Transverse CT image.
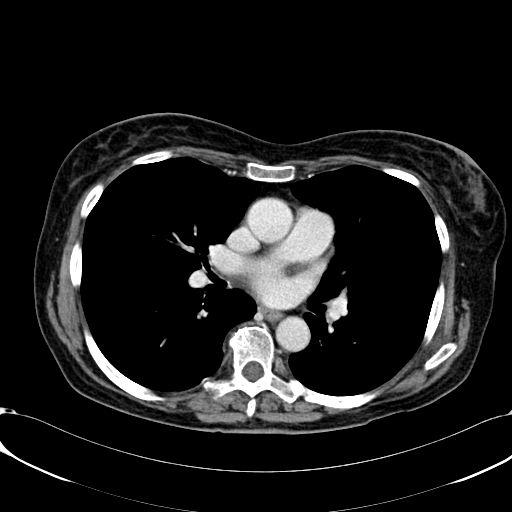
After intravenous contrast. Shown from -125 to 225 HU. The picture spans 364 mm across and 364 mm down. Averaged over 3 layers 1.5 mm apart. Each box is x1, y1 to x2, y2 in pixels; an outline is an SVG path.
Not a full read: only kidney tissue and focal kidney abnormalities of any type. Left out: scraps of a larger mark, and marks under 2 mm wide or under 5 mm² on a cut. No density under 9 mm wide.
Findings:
The slice lies above the level of the kidneys, by roughly 16 cm; no kidney tissue is cut.